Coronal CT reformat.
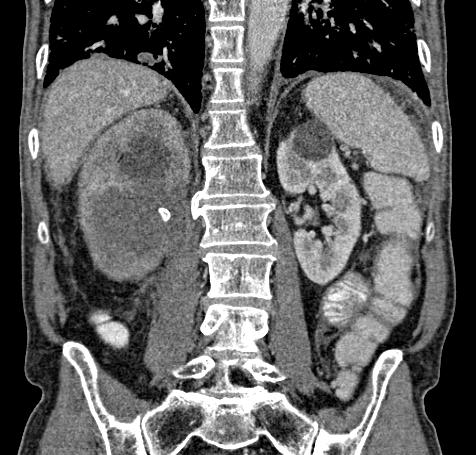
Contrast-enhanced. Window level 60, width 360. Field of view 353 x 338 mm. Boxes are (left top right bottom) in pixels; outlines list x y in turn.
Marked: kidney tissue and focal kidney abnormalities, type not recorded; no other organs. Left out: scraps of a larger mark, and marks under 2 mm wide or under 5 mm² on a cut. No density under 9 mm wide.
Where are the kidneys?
Right kidney tissue: outline (143 109 163 110 175 120 175 126 184 142 188 152 188 159 192 165 189 172 188 181 180 178 185 174 179 171 168 175 166 179 158 179 164 169 172 163 172 160 168 153 156 141 150 136 143 134 134 139 126 152 119 159 120 169 131 179 122 180 119 182 98 182 95 185 92 195 96 196 96 199 85 207 84 212 89 217 96 230 96 242 99 247 113 248 116 251 133 252 140 255 144 255 148 252 167 246 164 251 164 255 160 260 159 265 150 273 142 274 138 277 117 278 114 276 110 276 106 273 106 270 103 267 97 265 93 260 93 257 88 248 88 243 84 235 84 226 78 218 77 209 79 203 78 192 80 188 80 174 83 169 83 157 97 138 129 115 132 115). Left kidney tissue: outline (293 130 295 131 292 139 292 150 300 158 307 159 309 161 319 161 325 159 331 153 331 149 335 143 338 153 351 177 349 182 354 184 358 190 359 195 362 198 361 234 359 236 358 241 351 252 350 257 343 270 332 281 323 286 312 282 305 275 304 271 301 268 295 249 295 233 298 229 304 229 308 232 314 233 316 235 315 239 320 241 322 246 325 249 326 249 328 247 326 235 331 231 330 226 332 224 332 219 327 212 330 209 331 202 329 200 324 200 320 196 320 191 317 188 307 188 302 194 299 194 297 196 288 194 284 190 283 185 278 179 277 151 281 143).
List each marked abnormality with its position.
The right kidney has an abnormality of 8.5 x 7.3 cm, outline (176 171 186 173 178 177 183 178 188 182 184 194 186 197 186 207 188 214 185 220 185 231 179 242 174 242 168 246 162 247 145 255 139 255 131 252 115 251 112 248 97 247 96 231 91 221 84 213 85 206 96 198 95 196 91 195 96 182 117 182 120 180 129 179 165 179 167 175 174 173); about 35 HU inside, with spots above 300 HU.
The left kidney has an abnormality of 3.2 x 3.2 cm, upper third, outline (305 121 323 121 331 131 333 136 333 147 331 150 331 154 326 159 320 161 308 161 299 158 292 151 292 138 294 132 297 127); average density 5 HU, hypodense to the adjacent parenchyma (95 HU).
Left renal abnormality, at (347 179 355 184); smaller than 5 mm in this plane.